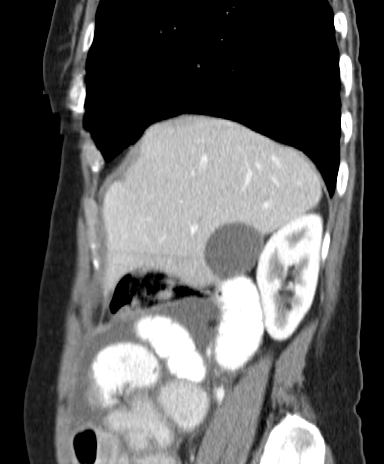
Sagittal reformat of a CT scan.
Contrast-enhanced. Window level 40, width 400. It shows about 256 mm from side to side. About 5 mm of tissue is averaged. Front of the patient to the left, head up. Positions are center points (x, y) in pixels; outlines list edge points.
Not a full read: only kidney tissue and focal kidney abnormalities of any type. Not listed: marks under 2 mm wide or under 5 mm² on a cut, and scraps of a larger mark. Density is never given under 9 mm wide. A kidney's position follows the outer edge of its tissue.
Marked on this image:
Right kidney tissue: outline (309, 214) (319, 215) (322, 219) (322, 239) (320, 246) (319, 275) (314, 297) (294, 333) (284, 340) (275, 340) (267, 332) (265, 326) (264, 307) (257, 282) (258, 258) (275, 232) (296, 219).
The right kidney shows no marked lesion here.